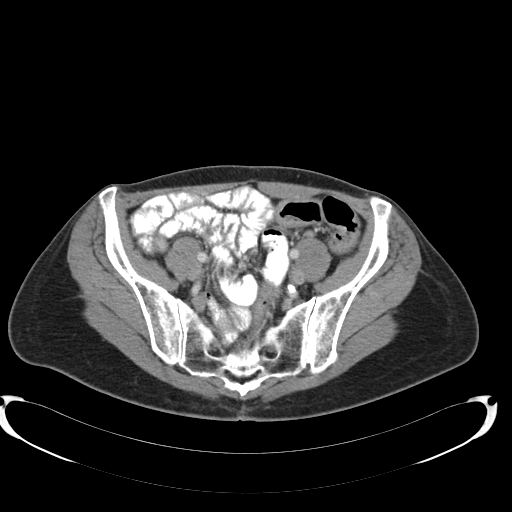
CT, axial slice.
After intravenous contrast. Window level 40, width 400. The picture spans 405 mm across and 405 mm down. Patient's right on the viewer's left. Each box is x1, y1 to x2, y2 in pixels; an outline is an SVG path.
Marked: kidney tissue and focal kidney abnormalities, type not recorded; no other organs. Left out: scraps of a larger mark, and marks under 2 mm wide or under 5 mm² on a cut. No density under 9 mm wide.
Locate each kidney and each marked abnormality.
No kidney is on this slice, which lies roughly 9 cm below the level of the kidney.